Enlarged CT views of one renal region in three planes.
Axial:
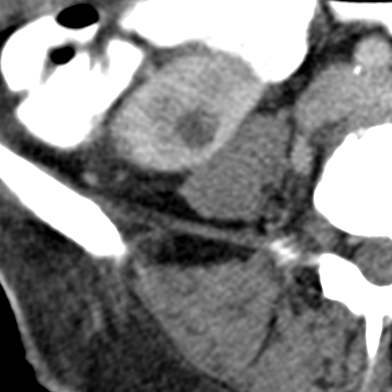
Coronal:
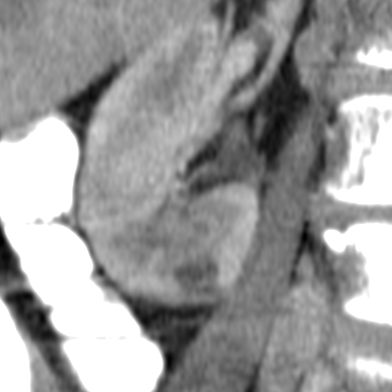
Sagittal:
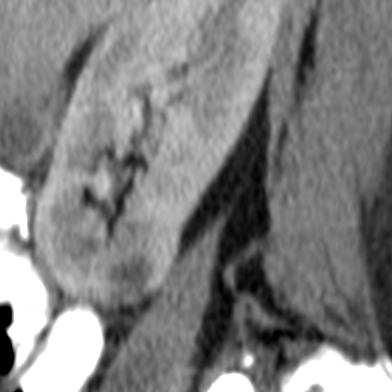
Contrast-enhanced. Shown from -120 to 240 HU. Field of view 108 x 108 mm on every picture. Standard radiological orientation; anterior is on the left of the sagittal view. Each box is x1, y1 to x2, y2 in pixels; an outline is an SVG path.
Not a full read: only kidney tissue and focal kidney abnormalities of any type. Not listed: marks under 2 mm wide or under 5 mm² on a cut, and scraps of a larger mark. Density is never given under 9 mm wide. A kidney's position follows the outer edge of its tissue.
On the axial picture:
Right kidney tissue: x1=111 y1=59 x2=259 y2=173, at the level of its lower pole.
The right kidney has a lesion of 1.1 x 1.0 cm, outline M189 113H212L216 117V134L207 144H186L182 140L179 134V124Z; attenuation near 15 HU, lower than the kidney tissue beside it (about 110 HU).
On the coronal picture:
Right kidney tissue: x1=77 y1=14 x2=261 y2=307.
The right kidney has a lesion of 1.1 x 0.9 cm, lower pole, outline M204 260H210L214 267L215 280L212 285L202 292L183 291L177 273L178 271L181 267L185 265L198 264Z.
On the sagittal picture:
Right kidney tissue: outline M161 0H288L270 43L266 66L256 99L224 159L215 168L192 209L158 285L144 293L140 290L147 270L146 267L138 260H134L127 265H117L111 272L112 283L122 292L138 290L141 297L134 303H121L111 308L95 302L88 293L68 290L62 278L41 251L37 239V214L49 169L57 152L63 124L74 92L79 87L82 70L97 49L104 33L111 29L118 20L127 19Z (partly outside the picture).
- The right kidney has a lesion of 1.1 x 0.9 cm, lower pole, outline M133 260H140L147 267V274L144 280V283L136 292L131 293L121 292L112 285L111 275L112 267L115 265L128 264Z.
The lesion at x1=177 y1=111 x2=218 y2=146 (axial), x1=175 y1=258 x2=217 y2=294 (coronal) and x1=109 y1=258 x2=149 y2=295 (sagittal) is one and the same: right kidney, lower pole, 10 mm wide, 10 mm deep and 9 mm tall on these cuts.